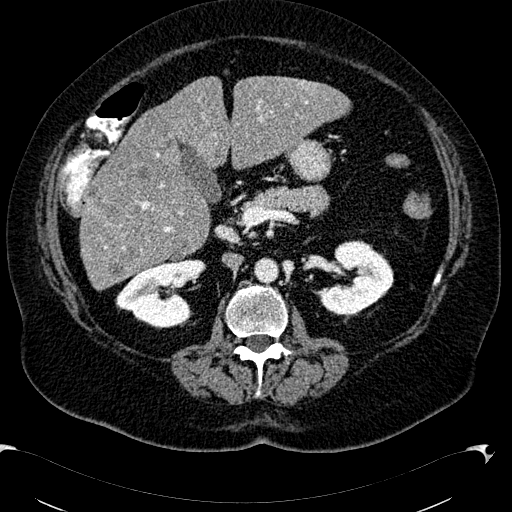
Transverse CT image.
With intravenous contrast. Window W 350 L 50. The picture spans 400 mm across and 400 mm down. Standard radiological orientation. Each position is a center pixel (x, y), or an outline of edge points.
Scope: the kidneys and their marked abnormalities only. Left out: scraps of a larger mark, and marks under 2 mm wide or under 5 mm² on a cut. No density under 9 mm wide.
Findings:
Right kidney tissue: outline (186, 261) (204, 262) (205, 270) (196, 279) (187, 280) (184, 283) (184, 286) (176, 286) (173, 283) (171, 283) (169, 285) (161, 285) (157, 288) (157, 292) (159, 293) (159, 297) (162, 301) (165, 301) (169, 298) (178, 296) (182, 298) (182, 300) (186, 303) (189, 316) (183, 324) (173, 326) (156, 326) (148, 324) (146, 321) (138, 319) (131, 310) (127, 310) (126, 308) (117, 306) (117, 296) (127, 286) (128, 283) (138, 274) (146, 270) (156, 268) (157, 266) (166, 264) (179, 264) (180, 262). Left kidney tissue: outline (348, 242) (364, 242) (369, 244) (373, 250) (380, 253) (387, 260) (390, 269) (392, 270) (393, 283) (388, 291) (383, 295) (383, 297) (381, 297) (372, 305) (366, 307) (364, 310) (359, 311) (357, 314) (343, 315) (337, 314) (336, 312) (329, 310) (324, 305) (320, 292) (326, 288) (350, 287) (353, 283) (353, 280) (357, 277) (358, 270) (356, 268) (344, 268) (342, 263) (335, 255) (337, 254) (338, 247), at the level of its mid portion.
No focal lesion is recorded in either kidney on this cut.